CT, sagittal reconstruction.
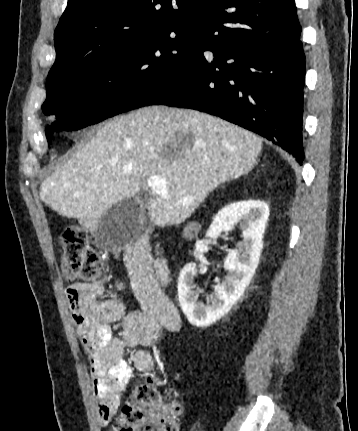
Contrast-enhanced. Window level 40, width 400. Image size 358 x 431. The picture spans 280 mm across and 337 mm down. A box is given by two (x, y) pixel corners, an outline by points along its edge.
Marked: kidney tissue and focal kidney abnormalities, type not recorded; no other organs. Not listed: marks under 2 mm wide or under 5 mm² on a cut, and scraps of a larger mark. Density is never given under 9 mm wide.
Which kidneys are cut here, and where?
Right kidney tissue: in two parts, outline (244, 200) (261, 200) (267, 203) (269, 207) (268, 223) (263, 238) (263, 248) (260, 253) (260, 261) (258, 267) (255, 270) (254, 278) (251, 281) (249, 287) (245, 291) (245, 294) (240, 300) (240, 302) (225, 318) (219, 320) (208, 328) (195, 328) (190, 324) (182, 312) (178, 300) (178, 278) (181, 270) (188, 263) (194, 263) (196, 265) (198, 276) (194, 282) (196, 285) (203, 290) (200, 296) (200, 298) (202, 302) (204, 302) (207, 298) (207, 295) (211, 294) (214, 291) (214, 287) (226, 275) (226, 258) (228, 254) (237, 246) (237, 244) (242, 239) (242, 230) (238, 225) (236, 226) (229, 233) (223, 233) (220, 236) (212, 239) (207, 236) (207, 232) (219, 211) (231, 203) (240, 202) and (194, 239)-(210, 258).
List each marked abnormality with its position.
The right kidney has a focal abnormality of 17 x 12 mm, anterior part, at (182, 221)-(202, 241); about 50 HU inside, hypodense to the adjacent parenchyma (170 HU).